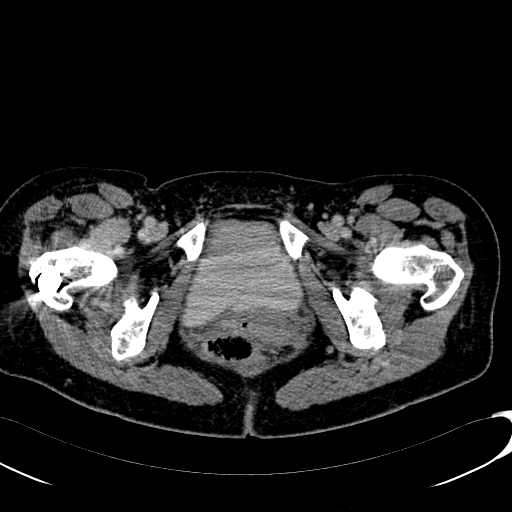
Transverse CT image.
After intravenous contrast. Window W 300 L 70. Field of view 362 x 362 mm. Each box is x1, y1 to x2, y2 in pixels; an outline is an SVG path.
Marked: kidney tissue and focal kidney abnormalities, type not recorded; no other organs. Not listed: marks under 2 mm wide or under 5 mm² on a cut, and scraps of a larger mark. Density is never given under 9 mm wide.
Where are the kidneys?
The slice lies below the level of the kidneys, by roughly 21 cm; no kidney tissue is cut.
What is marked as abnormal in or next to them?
None.